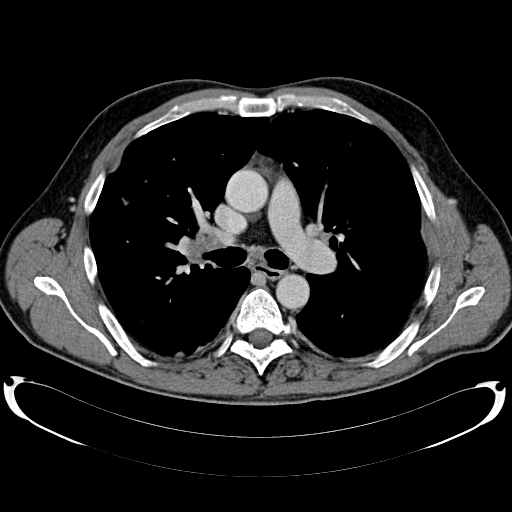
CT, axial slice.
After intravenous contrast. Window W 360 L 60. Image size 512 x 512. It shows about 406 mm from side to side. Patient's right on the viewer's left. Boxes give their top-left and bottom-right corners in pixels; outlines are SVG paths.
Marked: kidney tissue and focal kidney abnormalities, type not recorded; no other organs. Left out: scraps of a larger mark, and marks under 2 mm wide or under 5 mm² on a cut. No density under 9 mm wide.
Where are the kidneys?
The slice lies above the level of the kidneys, by roughly 17 cm; no kidney tissue is cut.
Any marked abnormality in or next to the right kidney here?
No.
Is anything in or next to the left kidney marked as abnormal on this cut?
No.